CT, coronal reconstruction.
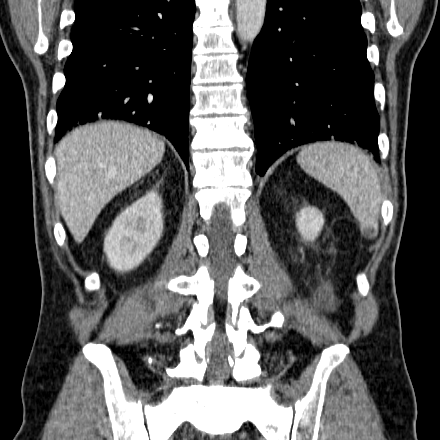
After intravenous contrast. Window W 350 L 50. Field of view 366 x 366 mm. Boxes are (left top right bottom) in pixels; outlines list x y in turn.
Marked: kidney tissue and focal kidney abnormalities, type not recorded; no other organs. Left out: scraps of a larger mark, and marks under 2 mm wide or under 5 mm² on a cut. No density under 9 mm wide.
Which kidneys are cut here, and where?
Right kidney tissue: (102 189 166 276). Left kidney (293 202 325 242).
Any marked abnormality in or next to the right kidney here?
No. No focal abnormality is marked in the right kidney on this image.
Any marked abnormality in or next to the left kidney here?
Yes. Lesion of the left kidney, 30 by 24 mm, outline (319 279 331 279 333 280 332 283 334 286 334 291 337 305 333 312 330 314 320 314 311 304 310 292 314 283); on this cut it lies apart from the kidney tissue, which it reaches on other slices; attenuation near 10 HU.